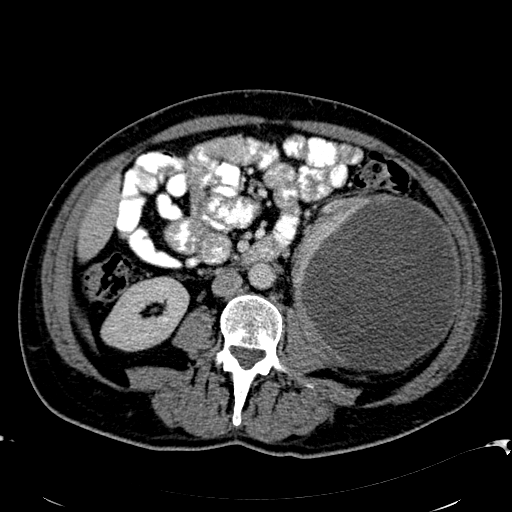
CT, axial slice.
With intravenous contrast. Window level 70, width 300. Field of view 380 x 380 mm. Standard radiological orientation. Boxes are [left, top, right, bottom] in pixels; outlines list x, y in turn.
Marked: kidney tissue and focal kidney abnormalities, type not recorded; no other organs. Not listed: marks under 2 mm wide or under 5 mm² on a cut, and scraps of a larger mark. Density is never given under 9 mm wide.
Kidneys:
Right kidney [99, 277, 192, 352]. Left kidney tissue: outline [369, 194, 374, 195, 361, 204, 354, 213, 336, 227, 309, 257, 306, 272, 303, 279, 302, 302, 309, 321, 324, 343, 342, 361, 354, 367, 352, 369, 334, 365, 326, 361, 319, 357, 310, 346, 303, 332, 299, 312, 291, 290, 291, 276, 295, 266, 296, 253, 308, 228, 318, 214, 326, 206, 333, 202, 355, 199].
The left kidney has an abnormality of 132 mm, outline [374, 195, 395, 195, 405, 197, 413, 200, 428, 209, 441, 220, 449, 231, 456, 248, 459, 260, 459, 300, 454, 317, 451, 320, 445, 337, 435, 350, 422, 357, 412, 365, 394, 372, 387, 373, 361, 370, 349, 366, 341, 361, 324, 344, 309, 322, 302, 303, 303, 278, 306, 271, 309, 256, 335, 227, 353, 213, 360, 204]; about 15 HU inside, close to water in density.
The right kidney shows no marked abnormality here.